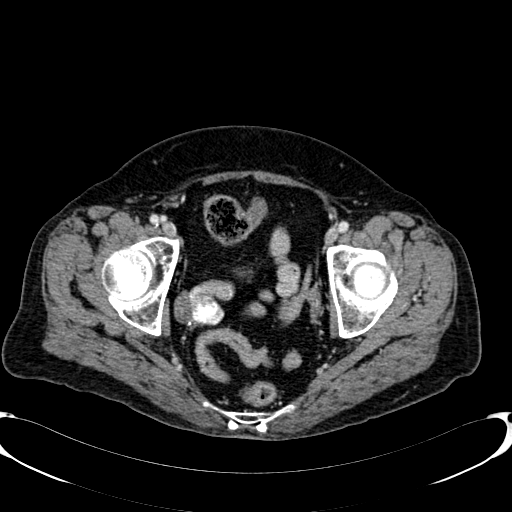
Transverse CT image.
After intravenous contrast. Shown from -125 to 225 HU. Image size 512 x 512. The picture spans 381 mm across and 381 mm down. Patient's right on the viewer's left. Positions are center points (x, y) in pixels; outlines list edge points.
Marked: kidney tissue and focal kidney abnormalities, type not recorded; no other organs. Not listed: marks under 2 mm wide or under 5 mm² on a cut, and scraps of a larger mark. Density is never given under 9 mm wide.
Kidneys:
No kidney is on this slice, which lies about 12 cm below the level of the kidney.